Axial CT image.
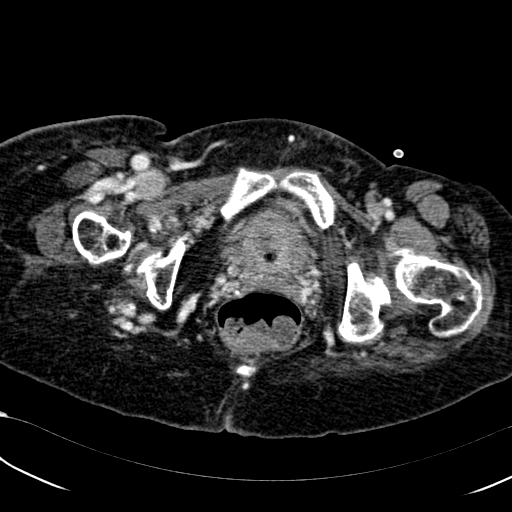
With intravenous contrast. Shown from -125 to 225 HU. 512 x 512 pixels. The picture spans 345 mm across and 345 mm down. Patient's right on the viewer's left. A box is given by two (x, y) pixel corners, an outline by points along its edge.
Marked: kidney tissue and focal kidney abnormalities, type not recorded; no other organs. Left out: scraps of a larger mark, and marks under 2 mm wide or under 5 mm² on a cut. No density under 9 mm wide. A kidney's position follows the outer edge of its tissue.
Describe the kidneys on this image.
This slice is about 20 cm below the level of the kidney and shows no kidney.